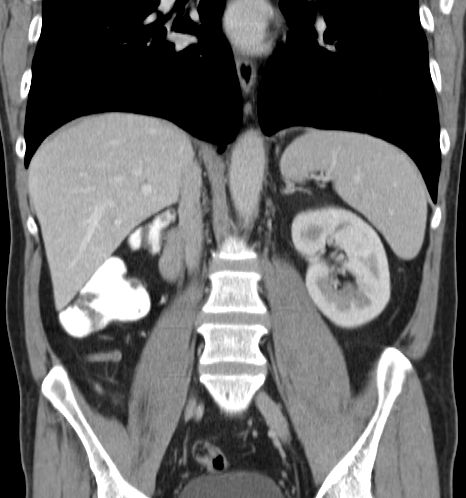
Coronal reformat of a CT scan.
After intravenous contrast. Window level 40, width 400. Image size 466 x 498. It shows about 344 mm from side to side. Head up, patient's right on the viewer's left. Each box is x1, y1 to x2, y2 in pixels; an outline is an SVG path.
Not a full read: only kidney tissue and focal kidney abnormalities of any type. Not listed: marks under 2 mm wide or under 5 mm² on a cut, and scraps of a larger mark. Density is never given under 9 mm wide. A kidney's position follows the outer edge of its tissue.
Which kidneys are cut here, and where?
The right kidney is absent. The left renal parenchyma is at x1=290 y1=206 x2=393 y2=330.
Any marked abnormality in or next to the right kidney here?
No.
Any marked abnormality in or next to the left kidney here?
None to list on this cut.